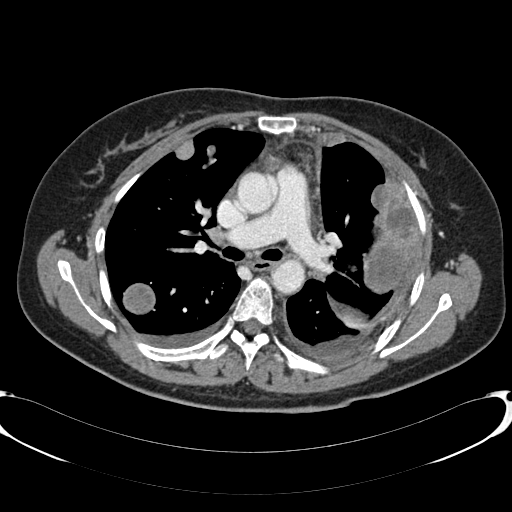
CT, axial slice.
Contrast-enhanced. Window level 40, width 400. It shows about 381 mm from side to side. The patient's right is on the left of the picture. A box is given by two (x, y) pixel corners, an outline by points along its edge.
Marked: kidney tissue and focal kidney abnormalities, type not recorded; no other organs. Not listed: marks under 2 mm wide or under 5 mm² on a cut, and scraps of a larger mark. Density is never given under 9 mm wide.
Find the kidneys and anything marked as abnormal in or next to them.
This slice is roughly 12 cm above the level of the kidneys and shows no kidney.